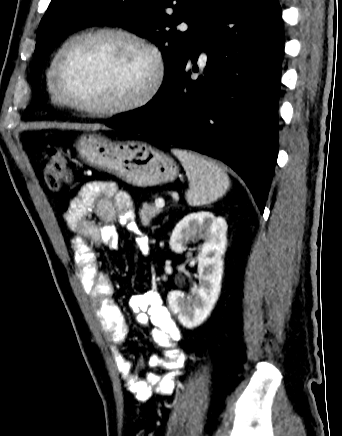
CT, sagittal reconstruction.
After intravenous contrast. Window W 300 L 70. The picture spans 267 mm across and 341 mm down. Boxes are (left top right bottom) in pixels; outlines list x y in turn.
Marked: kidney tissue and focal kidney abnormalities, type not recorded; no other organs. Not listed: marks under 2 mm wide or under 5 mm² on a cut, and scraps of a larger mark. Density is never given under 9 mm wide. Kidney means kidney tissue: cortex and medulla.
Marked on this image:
Left kidney tissue: outline (201 211 209 211 213 213 216 217 223 218 226 221 228 226 228 246 227 251 225 253 226 257 224 261 223 283 218 301 202 324 194 329 186 329 178 323 175 316 171 312 168 306 168 294 170 291 183 291 188 296 191 293 192 289 196 286 199 281 199 249 205 242 202 240 194 244 192 241 189 241 187 243 187 251 174 252 170 247 169 240 176 225 182 217 187 216 191 213).
No abnormality is recorded in the left kidney on this cut.